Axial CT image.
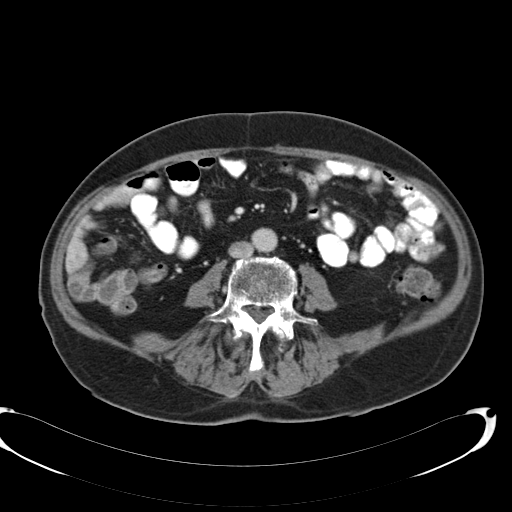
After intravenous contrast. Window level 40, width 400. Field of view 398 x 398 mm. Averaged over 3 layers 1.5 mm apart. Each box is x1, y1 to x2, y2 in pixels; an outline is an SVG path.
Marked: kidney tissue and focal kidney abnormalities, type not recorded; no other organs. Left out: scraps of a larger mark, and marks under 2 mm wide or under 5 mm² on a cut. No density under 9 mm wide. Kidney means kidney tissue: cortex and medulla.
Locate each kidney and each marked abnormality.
This slice is about 3 cm below the level of the kidneys and shows no kidney.